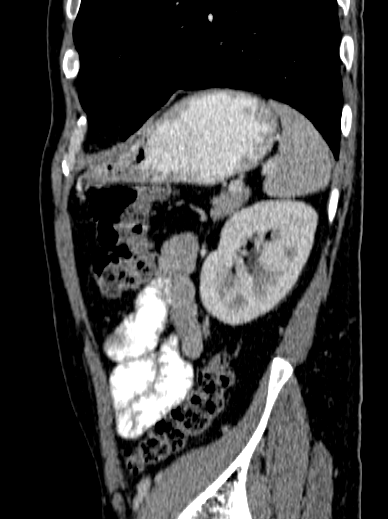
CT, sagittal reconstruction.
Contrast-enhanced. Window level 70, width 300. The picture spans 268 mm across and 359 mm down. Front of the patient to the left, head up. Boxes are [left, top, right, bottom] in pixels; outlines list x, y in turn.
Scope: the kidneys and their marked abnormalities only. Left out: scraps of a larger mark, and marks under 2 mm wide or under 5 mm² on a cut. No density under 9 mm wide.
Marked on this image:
Left kidney tissue: outline [260, 202, 298, 202, 300, 204, 309, 206, 313, 208, 315, 213, 318, 215, 317, 228, 313, 238, 313, 243, 308, 260, 303, 266, 295, 284, 287, 292, 286, 295, 271, 310, 256, 317, 252, 321, 243, 323, 241, 325, 230, 325, 222, 321, 221, 319, 215, 317, 207, 310, 203, 303, 203, 296, 201, 291, 201, 273, 205, 261, 210, 252, 217, 248, 223, 231, 223, 226, 230, 215, 234, 215, 237, 211, 243, 210, 249, 206, 253, 206].
The left kidney shows no marked focal abnormality here.